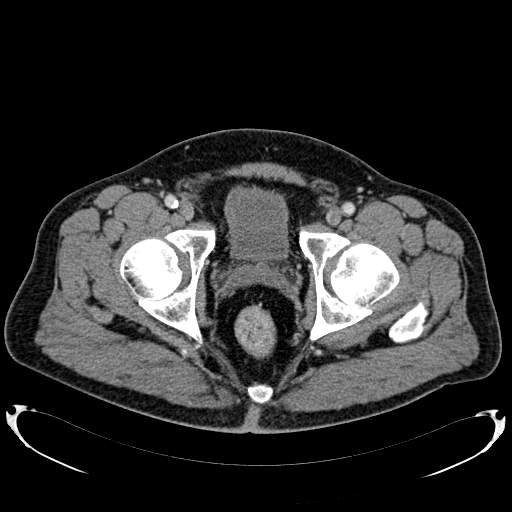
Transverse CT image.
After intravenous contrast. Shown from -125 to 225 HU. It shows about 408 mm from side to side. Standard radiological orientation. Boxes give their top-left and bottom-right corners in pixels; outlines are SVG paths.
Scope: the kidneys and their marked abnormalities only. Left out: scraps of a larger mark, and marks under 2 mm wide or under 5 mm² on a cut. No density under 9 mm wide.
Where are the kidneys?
This slice is roughly 14 cm below the level of the kidneys and shows no kidney.
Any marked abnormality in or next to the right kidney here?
No.
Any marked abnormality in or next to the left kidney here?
No.